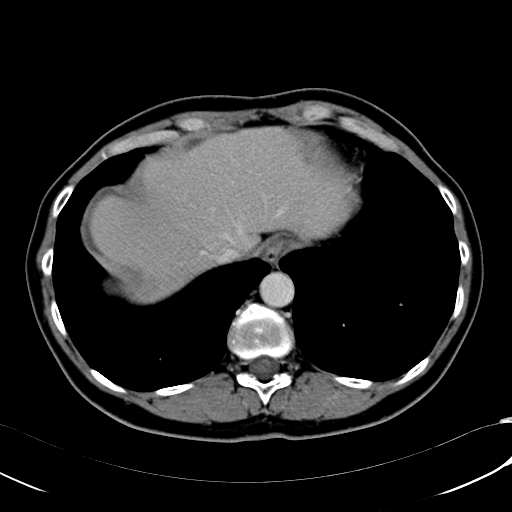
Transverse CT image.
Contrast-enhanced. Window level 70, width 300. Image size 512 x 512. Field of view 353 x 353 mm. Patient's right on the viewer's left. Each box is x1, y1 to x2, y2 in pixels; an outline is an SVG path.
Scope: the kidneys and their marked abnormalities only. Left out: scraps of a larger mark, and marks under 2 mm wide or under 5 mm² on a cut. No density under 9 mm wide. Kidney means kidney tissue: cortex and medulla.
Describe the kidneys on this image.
This slice is roughly 3 cm above the level of the kidneys and shows no kidney.